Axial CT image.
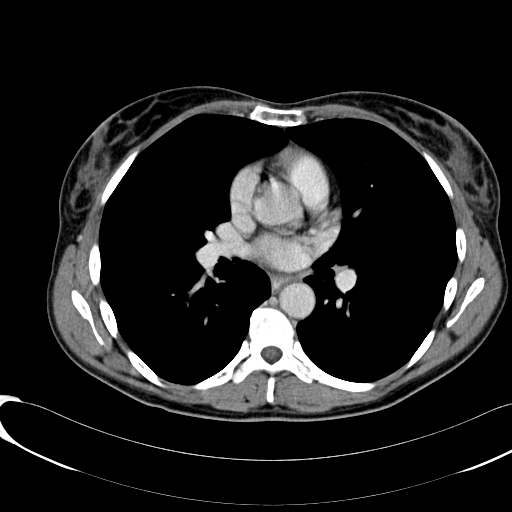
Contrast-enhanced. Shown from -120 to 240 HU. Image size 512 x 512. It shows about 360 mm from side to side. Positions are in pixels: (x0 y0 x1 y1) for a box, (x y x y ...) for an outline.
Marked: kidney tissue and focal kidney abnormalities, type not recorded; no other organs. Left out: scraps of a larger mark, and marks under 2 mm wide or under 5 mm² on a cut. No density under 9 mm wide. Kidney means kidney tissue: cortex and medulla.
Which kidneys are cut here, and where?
No kidney is on this slice, which lies roughly 11 cm above the level of the kidneys.
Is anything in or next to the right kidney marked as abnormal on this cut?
No.
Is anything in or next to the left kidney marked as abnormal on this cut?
No.